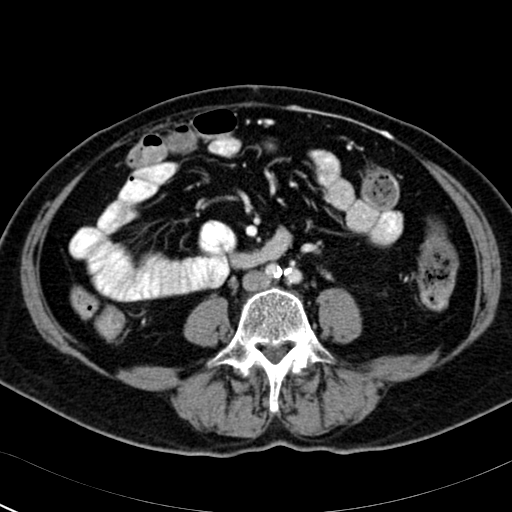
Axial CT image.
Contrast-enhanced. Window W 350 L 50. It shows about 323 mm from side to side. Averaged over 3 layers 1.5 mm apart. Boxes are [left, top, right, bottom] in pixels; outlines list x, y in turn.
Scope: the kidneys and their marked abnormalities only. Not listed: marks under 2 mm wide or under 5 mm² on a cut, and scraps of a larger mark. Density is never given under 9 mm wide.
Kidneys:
No kidney is on this slice, which lies less than 3 cm below the level of the kidneys.